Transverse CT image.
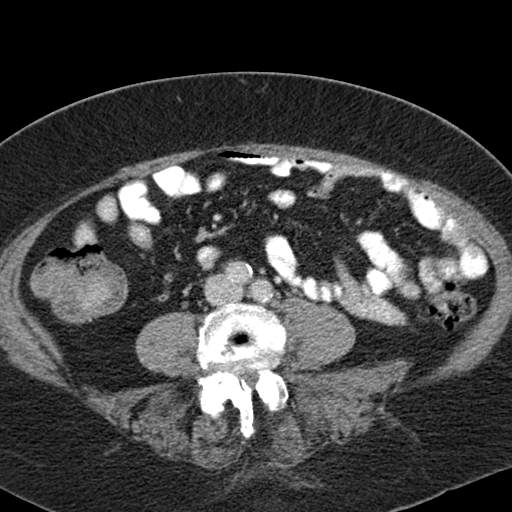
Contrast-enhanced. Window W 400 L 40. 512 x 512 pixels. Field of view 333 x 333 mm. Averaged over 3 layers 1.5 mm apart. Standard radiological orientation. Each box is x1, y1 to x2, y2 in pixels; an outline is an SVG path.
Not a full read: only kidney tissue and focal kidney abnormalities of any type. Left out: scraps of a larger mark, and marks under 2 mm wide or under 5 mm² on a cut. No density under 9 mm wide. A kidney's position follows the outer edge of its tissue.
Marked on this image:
This slice is less than 3 cm below the level of the kidneys and shows no kidney.